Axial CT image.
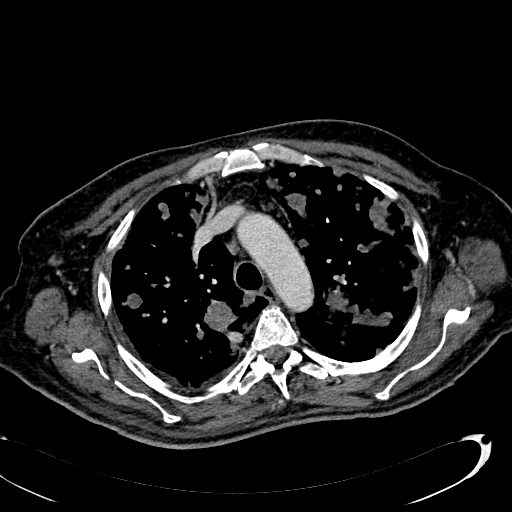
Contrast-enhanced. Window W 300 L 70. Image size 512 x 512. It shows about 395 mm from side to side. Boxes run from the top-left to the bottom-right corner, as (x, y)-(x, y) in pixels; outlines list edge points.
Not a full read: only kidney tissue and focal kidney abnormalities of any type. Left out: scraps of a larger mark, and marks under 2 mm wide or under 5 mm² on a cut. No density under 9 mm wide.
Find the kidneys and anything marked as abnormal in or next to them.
This slice is roughly 18 cm above the level of the kidneys and shows no kidney.